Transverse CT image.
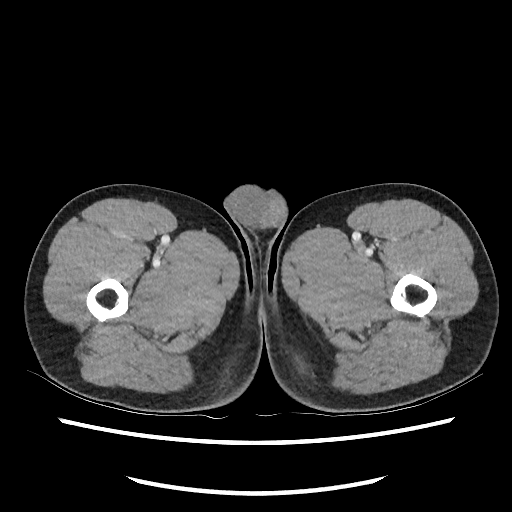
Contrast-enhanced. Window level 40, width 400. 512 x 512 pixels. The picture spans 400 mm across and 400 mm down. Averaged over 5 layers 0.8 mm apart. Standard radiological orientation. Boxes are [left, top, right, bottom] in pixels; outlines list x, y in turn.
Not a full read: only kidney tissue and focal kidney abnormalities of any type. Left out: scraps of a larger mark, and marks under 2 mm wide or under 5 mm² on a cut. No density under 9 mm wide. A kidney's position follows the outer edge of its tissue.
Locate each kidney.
The slice lies below the level of the kidneys, by about 27 cm; no kidney tissue is cut.
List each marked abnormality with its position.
None.